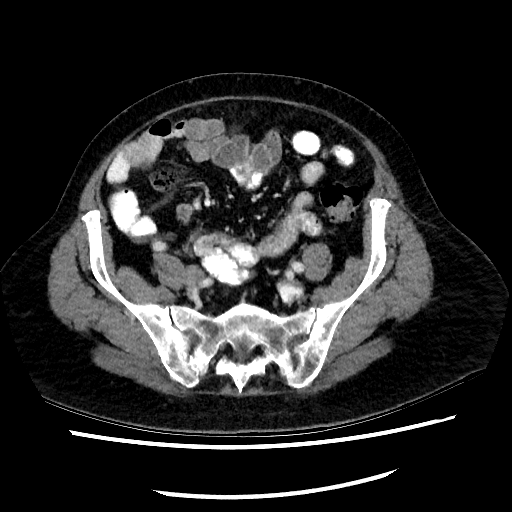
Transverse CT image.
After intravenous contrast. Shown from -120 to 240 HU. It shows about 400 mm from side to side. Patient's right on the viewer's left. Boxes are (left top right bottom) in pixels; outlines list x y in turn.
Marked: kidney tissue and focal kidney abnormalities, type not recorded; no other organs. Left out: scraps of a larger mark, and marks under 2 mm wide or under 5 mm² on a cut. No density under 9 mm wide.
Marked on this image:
This slice is roughly 5 cm below the level of the kidneys and shows no kidney.